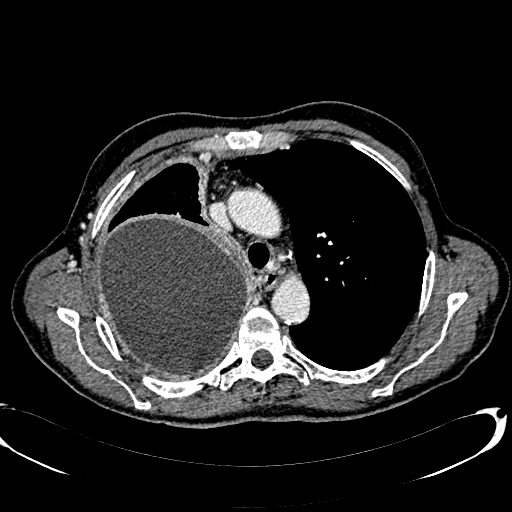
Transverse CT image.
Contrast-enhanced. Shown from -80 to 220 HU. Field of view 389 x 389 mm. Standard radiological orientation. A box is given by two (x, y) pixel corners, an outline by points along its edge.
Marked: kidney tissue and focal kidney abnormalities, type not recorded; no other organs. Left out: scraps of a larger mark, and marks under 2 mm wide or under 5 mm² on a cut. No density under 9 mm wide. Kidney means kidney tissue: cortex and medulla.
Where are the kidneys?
No kidney is on this slice, which lies roughly 20 cm above the level of the kidney.
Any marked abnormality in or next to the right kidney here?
No.
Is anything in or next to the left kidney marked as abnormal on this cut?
No.